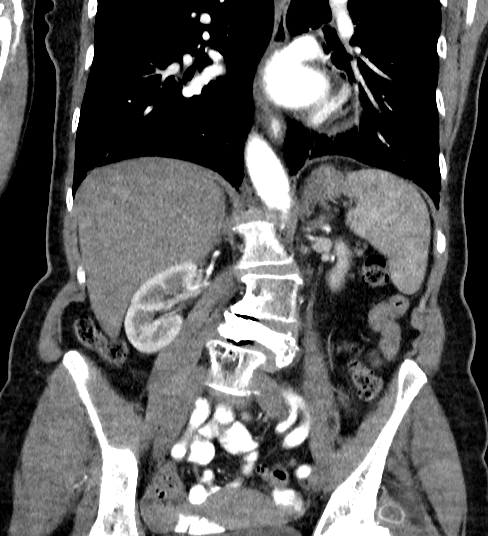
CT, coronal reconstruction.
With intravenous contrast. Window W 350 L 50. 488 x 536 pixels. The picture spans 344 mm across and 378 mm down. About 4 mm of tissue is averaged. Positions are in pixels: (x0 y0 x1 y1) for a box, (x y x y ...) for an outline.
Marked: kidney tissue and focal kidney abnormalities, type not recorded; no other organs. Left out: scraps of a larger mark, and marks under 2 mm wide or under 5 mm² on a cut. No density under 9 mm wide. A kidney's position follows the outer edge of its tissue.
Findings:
The right renal parenchyma is at (123 262 201 354). The left renal parenchyma is at (329 240 352 289).
No focal lesion is recorded in either kidney on this cut.